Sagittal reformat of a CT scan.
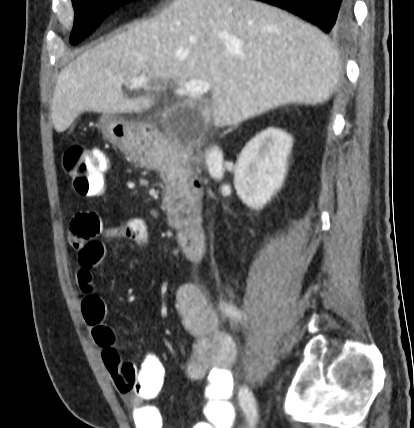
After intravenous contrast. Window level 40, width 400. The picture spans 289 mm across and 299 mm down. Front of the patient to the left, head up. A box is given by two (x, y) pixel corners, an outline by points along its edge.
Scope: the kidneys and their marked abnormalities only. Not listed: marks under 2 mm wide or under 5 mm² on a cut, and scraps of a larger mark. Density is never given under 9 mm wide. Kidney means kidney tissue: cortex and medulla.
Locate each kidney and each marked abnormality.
Right kidney (233, 124)-(295, 212).
No focal lesion is recorded in the right kidney on this cut.